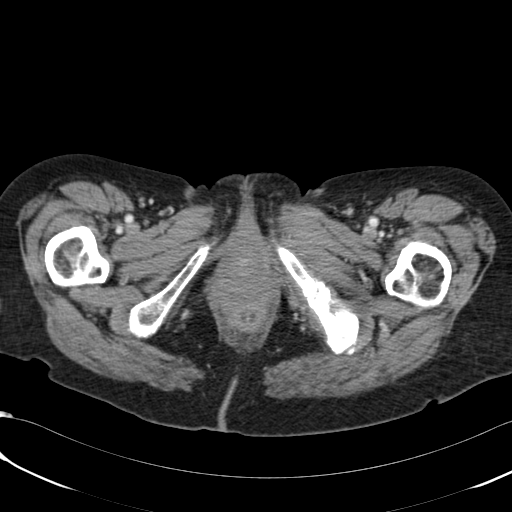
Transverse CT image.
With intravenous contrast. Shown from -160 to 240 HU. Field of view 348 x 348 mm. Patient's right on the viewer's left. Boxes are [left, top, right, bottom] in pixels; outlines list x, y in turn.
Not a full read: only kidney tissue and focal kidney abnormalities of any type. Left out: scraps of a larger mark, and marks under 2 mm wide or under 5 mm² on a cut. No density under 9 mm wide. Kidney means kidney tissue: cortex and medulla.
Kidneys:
No kidney is on this slice, which lies roughly 21 cm below the level of the kidneys.